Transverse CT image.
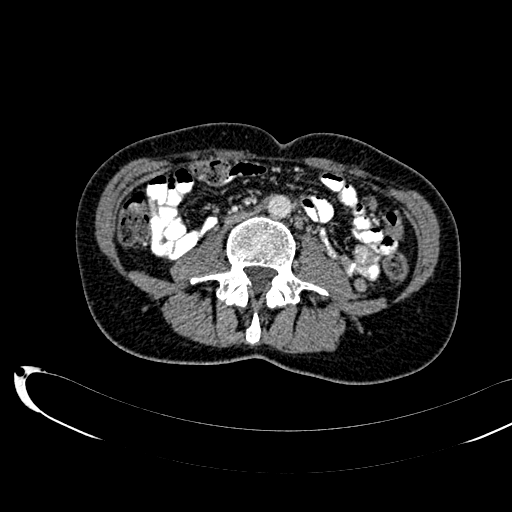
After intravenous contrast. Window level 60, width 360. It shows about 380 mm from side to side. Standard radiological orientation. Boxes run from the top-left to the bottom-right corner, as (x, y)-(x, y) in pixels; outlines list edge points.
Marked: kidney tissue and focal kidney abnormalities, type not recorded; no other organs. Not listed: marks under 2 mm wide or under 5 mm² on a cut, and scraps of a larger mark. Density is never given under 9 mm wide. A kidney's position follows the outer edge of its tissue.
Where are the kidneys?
The slice lies below the level of the kidneys, by less than 3 cm; no kidney tissue is cut.
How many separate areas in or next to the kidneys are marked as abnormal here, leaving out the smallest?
None.